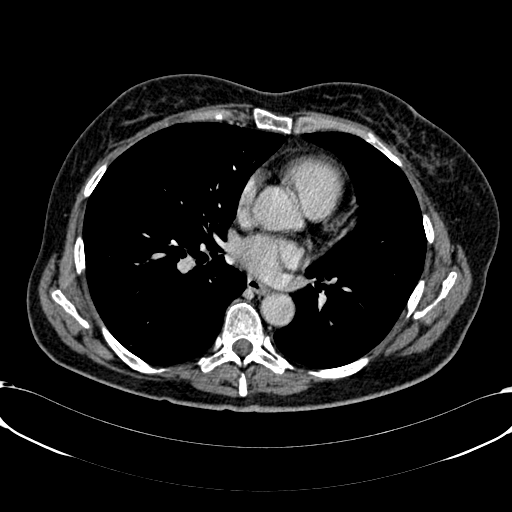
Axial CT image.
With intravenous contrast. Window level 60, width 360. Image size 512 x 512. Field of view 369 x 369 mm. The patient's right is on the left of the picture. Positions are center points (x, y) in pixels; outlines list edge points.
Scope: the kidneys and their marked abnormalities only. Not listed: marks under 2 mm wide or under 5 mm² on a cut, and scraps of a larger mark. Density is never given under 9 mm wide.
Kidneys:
No kidney is on this slice, which lies roughly 12 cm above the level of the kidneys.